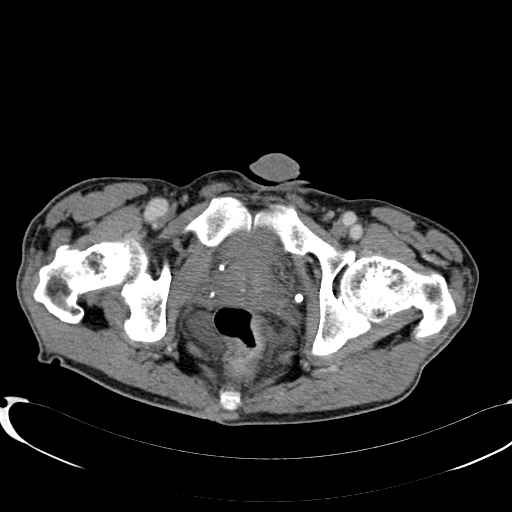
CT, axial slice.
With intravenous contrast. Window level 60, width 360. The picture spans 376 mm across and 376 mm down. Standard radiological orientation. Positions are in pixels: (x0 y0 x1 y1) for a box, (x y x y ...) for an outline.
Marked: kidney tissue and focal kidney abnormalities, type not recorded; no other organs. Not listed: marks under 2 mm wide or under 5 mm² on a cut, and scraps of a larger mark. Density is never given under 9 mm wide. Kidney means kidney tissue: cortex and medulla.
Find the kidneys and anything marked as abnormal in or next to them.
No kidney is on this slice, which lies about 20 cm below the level of the kidneys.